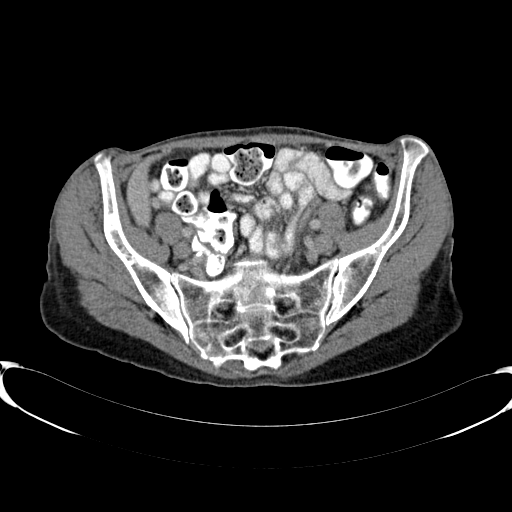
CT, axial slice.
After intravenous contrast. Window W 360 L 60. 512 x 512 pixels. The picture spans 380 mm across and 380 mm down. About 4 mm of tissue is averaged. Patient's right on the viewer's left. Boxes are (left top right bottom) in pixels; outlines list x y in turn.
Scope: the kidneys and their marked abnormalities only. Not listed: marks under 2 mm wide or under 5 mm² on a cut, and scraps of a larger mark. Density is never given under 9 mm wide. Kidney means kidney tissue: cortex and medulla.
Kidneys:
The slice lies below the level of the kidneys, by about 7 cm; no kidney tissue is cut.